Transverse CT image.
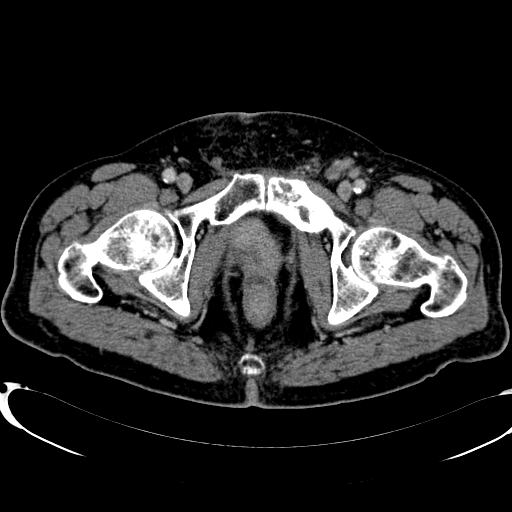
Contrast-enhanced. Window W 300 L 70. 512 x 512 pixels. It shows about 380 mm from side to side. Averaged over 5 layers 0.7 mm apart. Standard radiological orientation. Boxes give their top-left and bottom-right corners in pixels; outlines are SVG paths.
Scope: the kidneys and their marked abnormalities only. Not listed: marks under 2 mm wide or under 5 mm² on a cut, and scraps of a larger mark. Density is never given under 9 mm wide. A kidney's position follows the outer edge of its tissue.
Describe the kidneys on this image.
No kidney is on this slice, which lies roughly 16 cm below the level of the kidney.